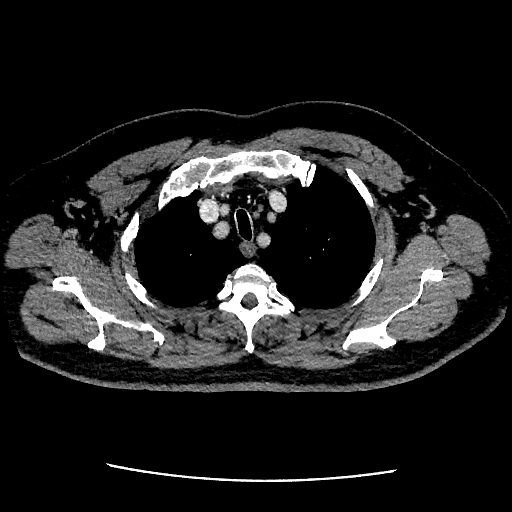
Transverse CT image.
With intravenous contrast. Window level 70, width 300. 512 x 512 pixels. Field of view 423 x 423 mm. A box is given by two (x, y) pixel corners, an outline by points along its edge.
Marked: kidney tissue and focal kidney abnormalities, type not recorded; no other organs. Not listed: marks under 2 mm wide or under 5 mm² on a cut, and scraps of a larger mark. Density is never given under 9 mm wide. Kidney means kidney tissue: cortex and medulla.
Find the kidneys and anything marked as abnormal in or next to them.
No kidney is on this slice, which lies about 24 cm above the level of the kidneys.